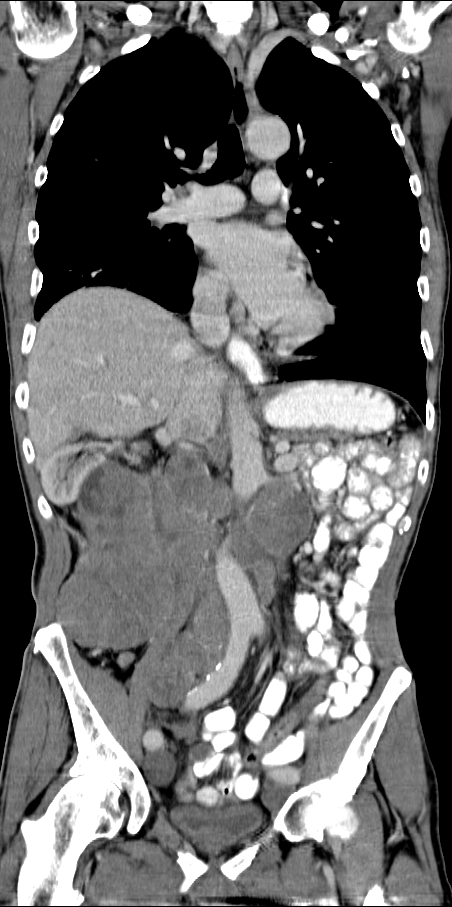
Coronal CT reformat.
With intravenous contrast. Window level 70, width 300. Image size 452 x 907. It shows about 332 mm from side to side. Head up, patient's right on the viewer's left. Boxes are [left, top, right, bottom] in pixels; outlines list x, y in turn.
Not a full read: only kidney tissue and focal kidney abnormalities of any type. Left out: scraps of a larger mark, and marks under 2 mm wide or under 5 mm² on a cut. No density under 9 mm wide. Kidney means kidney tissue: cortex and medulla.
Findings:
The right renal parenchyma is at [39, 441, 109, 507]. The left kidney is not seen on this cut.
No abnormality is recorded in the right kidney on this cut.